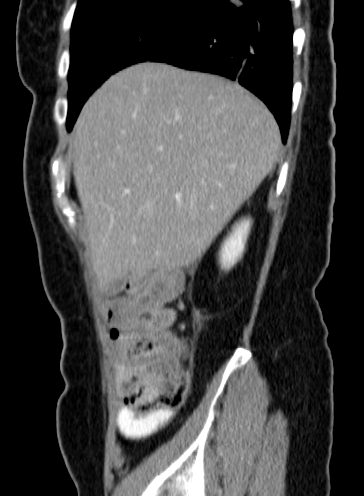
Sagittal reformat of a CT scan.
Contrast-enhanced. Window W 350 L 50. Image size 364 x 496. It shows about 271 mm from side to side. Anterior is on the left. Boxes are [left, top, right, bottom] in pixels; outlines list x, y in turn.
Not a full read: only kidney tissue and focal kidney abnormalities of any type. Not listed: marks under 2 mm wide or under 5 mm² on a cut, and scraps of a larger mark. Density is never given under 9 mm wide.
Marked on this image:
Right kidney tissue: [218, 219, 252, 269].
No focal abnormality is marked in the right kidney on this image.